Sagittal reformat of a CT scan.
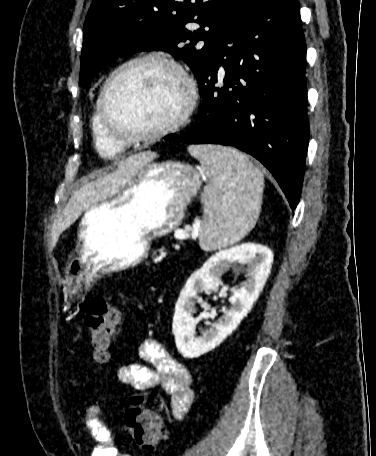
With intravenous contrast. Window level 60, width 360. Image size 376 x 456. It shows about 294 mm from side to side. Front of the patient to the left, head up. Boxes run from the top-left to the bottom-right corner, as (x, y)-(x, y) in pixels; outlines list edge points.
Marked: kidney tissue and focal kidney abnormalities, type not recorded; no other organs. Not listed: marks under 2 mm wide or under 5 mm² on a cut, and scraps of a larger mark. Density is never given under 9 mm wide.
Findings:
The left renal parenchyma is at (170, 240)-(275, 360).
The left kidney shows no marked focal abnormality here.